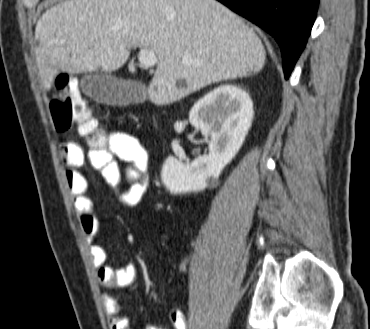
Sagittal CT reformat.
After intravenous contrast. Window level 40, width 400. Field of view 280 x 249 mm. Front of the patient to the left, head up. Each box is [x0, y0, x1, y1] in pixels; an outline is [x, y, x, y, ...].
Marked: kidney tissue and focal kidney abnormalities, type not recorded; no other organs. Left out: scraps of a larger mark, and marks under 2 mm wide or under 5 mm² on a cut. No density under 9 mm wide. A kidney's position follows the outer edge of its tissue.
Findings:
Right kidney tissue: outline [224, 83, 233, 83, 241, 87, 247, 93, 248, 97, 251, 100, 252, 117, 246, 136, 240, 148, 222, 169, 217, 178, 218, 180, 212, 176, 208, 179, 206, 183, 208, 188, 203, 188, 201, 190, 190, 190, 188, 192, 171, 192, 166, 188, 162, 180, 162, 169, 168, 158, 172, 156, 174, 158, 178, 158, 183, 163, 190, 162, 198, 156, 201, 156, 209, 151, 209, 142, 207, 138, 195, 129, 190, 122, 190, 109, 204, 95, 213, 91, 216, 87].
[{"finding": "lesion", "kidney": "right", "site": "posterior part", "size": "10 by 8 mm", "location": "[205, 175, 219, 189]"}]